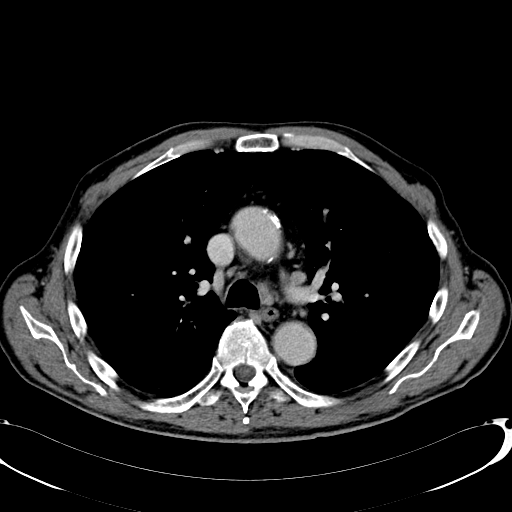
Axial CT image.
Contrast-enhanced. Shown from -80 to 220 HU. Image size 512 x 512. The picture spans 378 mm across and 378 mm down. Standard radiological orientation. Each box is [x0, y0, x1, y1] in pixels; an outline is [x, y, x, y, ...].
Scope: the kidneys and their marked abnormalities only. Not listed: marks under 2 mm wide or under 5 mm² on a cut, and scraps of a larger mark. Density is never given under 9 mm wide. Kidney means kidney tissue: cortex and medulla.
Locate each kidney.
No kidney is on this slice, which lies roughly 20 cm above the level of the kidneys.
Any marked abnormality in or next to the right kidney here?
No.
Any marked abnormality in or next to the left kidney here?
No.